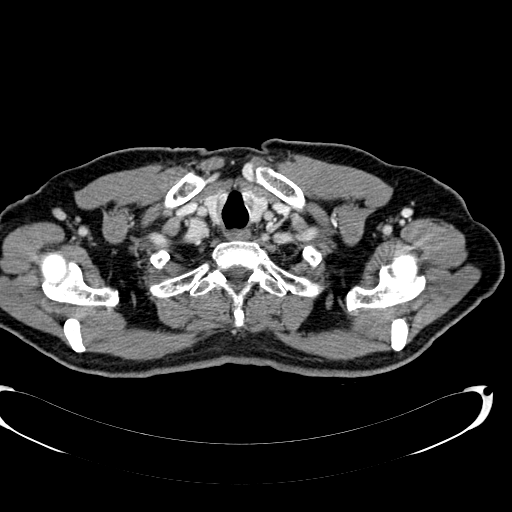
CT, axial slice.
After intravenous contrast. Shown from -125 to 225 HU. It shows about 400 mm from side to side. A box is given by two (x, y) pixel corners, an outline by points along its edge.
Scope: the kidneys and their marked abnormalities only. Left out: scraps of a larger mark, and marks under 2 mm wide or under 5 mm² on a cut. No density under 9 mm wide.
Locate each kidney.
This slice is roughly 29 cm above the level of the kidney and shows no kidney.
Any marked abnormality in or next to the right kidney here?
No.
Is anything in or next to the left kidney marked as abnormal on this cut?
No.